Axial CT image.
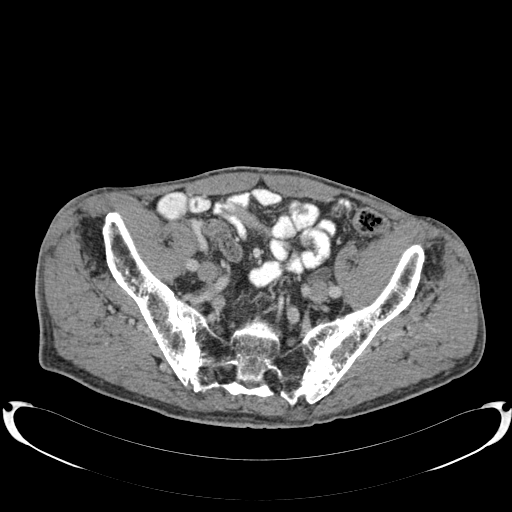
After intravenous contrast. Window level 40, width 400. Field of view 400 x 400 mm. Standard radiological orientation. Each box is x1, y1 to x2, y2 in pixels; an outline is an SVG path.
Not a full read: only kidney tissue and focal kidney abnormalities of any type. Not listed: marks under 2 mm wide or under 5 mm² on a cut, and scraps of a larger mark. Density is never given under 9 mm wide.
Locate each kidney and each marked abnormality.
No kidney is on this slice, which lies about 8 cm below the level of the kidneys.